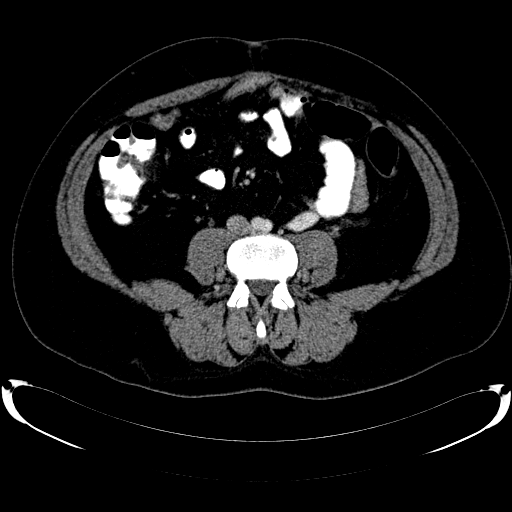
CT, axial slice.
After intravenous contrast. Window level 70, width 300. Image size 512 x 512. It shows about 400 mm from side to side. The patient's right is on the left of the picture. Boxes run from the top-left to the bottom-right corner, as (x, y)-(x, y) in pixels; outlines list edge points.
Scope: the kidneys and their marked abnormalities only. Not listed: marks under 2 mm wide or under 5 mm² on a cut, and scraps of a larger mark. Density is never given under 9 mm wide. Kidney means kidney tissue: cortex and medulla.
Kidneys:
This slice is less than 3 cm below the level of the kidneys and shows no kidney.